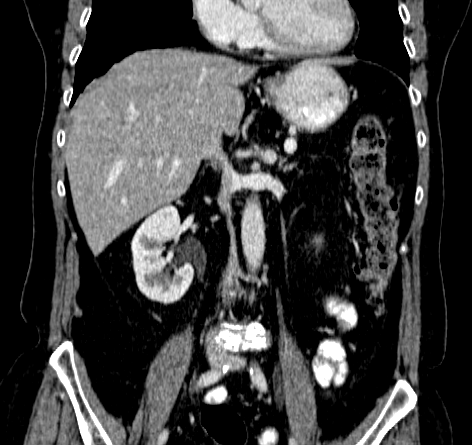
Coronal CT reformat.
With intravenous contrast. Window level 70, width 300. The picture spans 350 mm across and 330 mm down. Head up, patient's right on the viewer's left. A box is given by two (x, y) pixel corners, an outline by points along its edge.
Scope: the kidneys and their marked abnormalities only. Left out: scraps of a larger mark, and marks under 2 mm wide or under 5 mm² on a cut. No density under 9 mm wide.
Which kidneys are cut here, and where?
Right kidney (129, 204)-(196, 305). The left renal parenchyma is at (310, 230)-(326, 251).
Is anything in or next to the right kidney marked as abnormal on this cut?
No. No abnormality is recorded in the right kidney on this cut.
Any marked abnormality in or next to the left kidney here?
No. No focal abnormality is marked in the left kidney on this image.